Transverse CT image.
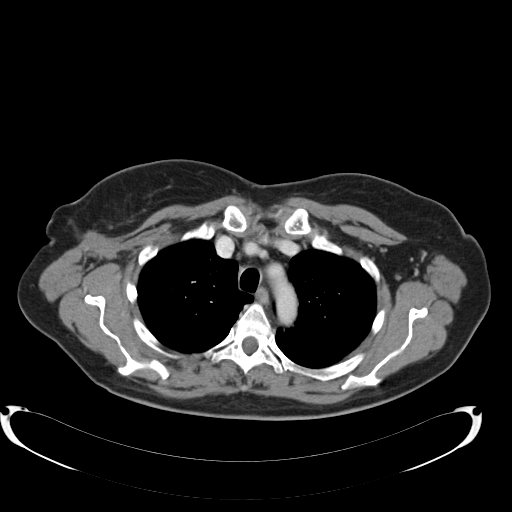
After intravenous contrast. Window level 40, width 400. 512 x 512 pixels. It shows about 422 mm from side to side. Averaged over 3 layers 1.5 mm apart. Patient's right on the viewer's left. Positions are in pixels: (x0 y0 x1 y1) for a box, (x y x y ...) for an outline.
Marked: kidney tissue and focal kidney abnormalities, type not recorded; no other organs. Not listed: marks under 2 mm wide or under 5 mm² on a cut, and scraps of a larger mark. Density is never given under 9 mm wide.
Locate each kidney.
The slice lies above the level of the kidneys, by about 18 cm; no kidney tissue is cut.
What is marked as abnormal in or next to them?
None.